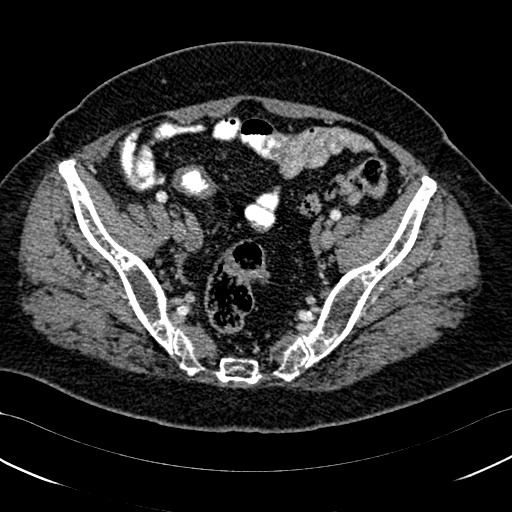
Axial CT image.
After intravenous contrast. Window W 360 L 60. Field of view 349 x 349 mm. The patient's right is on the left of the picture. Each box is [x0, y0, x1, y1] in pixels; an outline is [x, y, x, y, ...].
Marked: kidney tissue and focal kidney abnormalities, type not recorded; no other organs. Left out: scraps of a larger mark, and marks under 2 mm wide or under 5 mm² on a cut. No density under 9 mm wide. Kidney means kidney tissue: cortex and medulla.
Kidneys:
This slice is about 10 cm below the level of the kidneys and shows no kidney.